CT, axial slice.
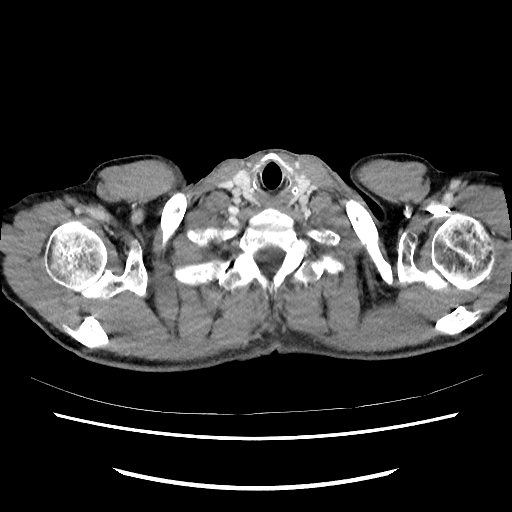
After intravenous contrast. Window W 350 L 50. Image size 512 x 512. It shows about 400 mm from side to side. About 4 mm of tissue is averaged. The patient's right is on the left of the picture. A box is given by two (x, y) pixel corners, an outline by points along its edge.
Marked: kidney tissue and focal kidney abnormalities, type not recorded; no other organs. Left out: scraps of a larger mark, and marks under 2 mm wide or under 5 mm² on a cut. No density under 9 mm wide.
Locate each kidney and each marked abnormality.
No kidney is on this slice, which lies about 28 cm above the level of the kidneys.